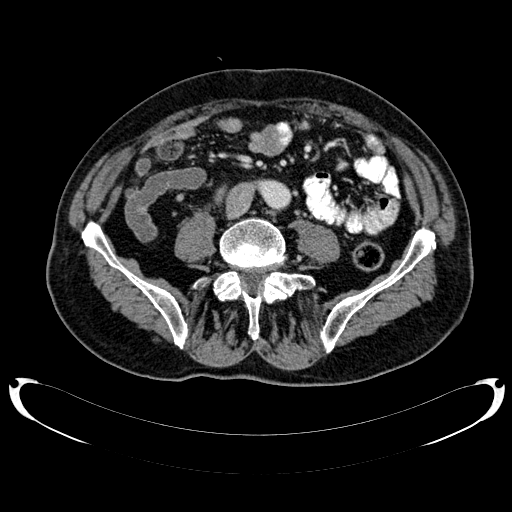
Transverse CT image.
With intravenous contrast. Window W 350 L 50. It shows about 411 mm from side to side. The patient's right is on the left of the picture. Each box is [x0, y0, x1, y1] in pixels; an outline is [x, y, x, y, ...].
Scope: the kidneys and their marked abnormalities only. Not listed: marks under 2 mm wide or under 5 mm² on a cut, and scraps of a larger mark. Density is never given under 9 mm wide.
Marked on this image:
This slice is less than 3 cm below the level of the kidneys and shows no kidney.